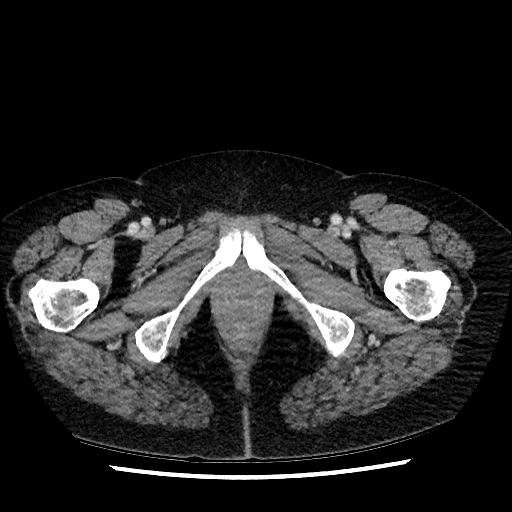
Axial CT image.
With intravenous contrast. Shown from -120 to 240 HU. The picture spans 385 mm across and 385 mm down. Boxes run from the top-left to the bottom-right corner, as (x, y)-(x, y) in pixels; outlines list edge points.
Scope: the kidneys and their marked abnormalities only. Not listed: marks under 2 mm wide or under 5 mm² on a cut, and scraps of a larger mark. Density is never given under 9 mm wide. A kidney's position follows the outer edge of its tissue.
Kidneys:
This slice is about 23 cm below the level of the kidneys and shows no kidney.